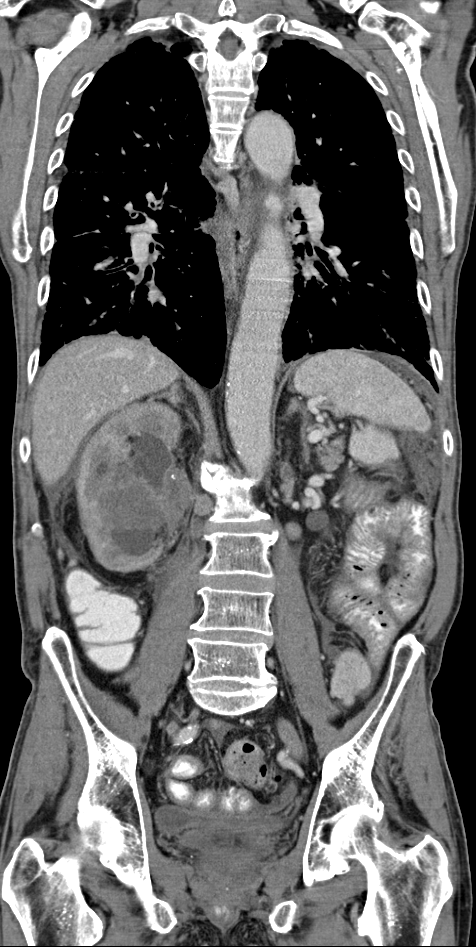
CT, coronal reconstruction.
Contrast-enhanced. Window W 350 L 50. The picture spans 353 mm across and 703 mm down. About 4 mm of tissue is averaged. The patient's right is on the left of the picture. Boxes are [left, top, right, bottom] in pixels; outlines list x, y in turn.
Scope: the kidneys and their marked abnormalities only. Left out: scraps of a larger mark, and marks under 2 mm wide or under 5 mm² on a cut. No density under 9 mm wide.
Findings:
Right kidney tissue: outline [147, 401, 154, 401, 168, 407, 177, 418, 181, 432, 181, 438, 175, 442, 176, 446, 167, 446, 163, 440, 149, 432, 144, 432, 139, 435, 130, 436, 126, 440, 126, 445, 122, 451, 123, 457, 129, 459, 130, 462, 122, 464, 104, 474, 91, 476, 86, 480, 87, 487, 84, 493, 89, 498, 97, 501, 98, 510, 106, 519, 106, 525, 129, 530, 117, 532, 110, 536, 113, 542, 117, 545, 122, 553, 130, 555, 141, 554, 156, 541, 163, 544, 163, 551, 160, 557, 152, 566, 148, 566, 145, 569, 138, 569, 130, 572, 114, 572, 107, 569, 99, 562, 91, 548, 89, 539, 85, 535, 83, 528, 83, 520, 80, 513, 80, 506, 77, 500, 74, 473, 78, 457, 83, 448, 90, 437, 107, 420, 134, 405]. No left kidney tissue is outlined on this cut, only the focal lesion.
| Finding and side | Description | Size on this cut | Attenuation | Position |
|---|---|---|---|---|
| focal lesion, right kidney | medial part | 81 by 49 mm | about 35 HU inside | outline [120, 464, 132, 464, 142, 477, 147, 479, 157, 487, 160, 485, 162, 477, 167, 469, 173, 467, 183, 469, 194, 487, 194, 493, 184, 503, 184, 505, 187, 511, 182, 518, 181, 522, 162, 524, 147, 529, 127, 529, 113, 526, 105, 526, 104, 522, 106, 520, 98, 511, 97, 502, 95, 500, 88, 498, 84, 494, 87, 485, 86, 478, 96, 474, 105, 473] |
| focal lesion, left kidney | - | 18 by 18 mm | - | [305, 509, 330, 532] |